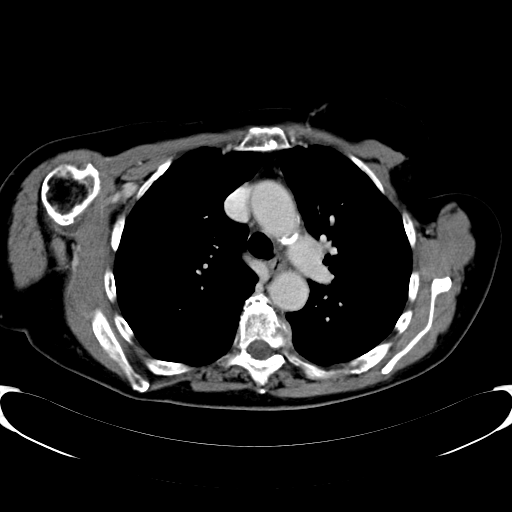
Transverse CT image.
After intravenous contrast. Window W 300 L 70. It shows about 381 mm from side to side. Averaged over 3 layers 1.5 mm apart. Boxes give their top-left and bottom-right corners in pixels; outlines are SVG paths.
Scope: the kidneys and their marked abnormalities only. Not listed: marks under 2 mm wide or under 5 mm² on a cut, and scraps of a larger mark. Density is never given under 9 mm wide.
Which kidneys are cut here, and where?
This slice is about 13 cm above the level of the kidneys and shows no kidney.
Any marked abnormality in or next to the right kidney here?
No.
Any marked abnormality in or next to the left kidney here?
No.